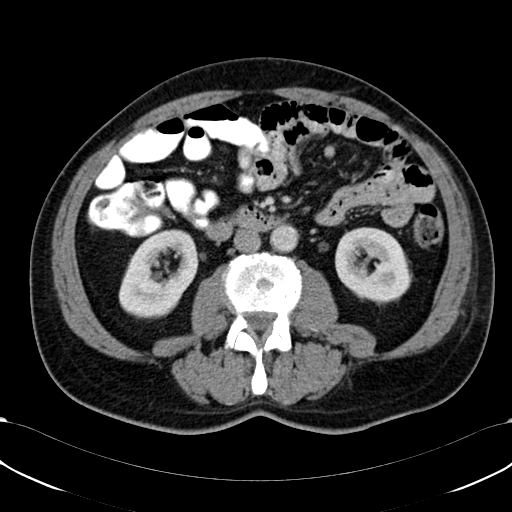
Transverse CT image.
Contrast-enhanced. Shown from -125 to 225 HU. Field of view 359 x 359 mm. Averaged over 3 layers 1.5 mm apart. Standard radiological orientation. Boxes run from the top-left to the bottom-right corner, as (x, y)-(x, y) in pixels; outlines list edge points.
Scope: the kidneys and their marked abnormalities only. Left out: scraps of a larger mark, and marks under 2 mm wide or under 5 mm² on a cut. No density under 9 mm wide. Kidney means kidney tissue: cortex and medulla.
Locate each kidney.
Right kidney tissue: outline (171, 230) (185, 232) (186, 234) (190, 235) (191, 239) (194, 242) (195, 250) (197, 251) (198, 267) (197, 271) (195, 272) (193, 281) (181, 293) (177, 305) (167, 315) (157, 318) (144, 318) (130, 314) (121, 305) (119, 297) (121, 284) (123, 283) (124, 275) (126, 274) (131, 258) (145, 241) (149, 240) (151, 237) (159, 234) (160, 232). Left kidney tissue: outline (358, 228) (375, 228) (388, 232) (401, 245) (406, 260) (408, 261) (409, 271) (411, 272) (411, 285) (402, 297) (389, 302) (377, 302) (372, 301) (371, 299) (361, 298) (358, 297) (353, 291) (349, 290) (347, 286) (339, 278) (337, 268) (335, 267) (335, 255) (338, 249) (339, 241) (347, 232) (356, 230).
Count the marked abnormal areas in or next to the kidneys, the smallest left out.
None.
No focal abnormality is recorded in either kidney on this cut.